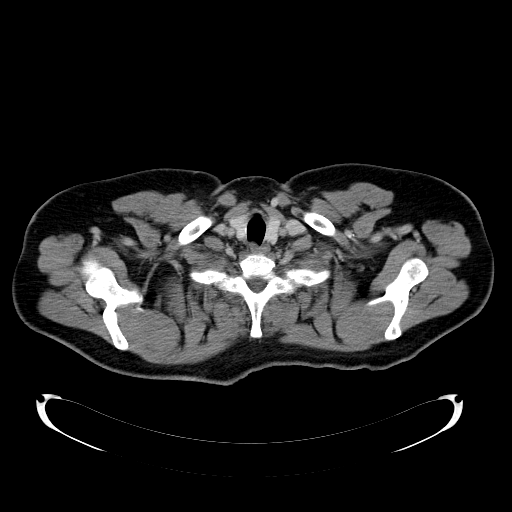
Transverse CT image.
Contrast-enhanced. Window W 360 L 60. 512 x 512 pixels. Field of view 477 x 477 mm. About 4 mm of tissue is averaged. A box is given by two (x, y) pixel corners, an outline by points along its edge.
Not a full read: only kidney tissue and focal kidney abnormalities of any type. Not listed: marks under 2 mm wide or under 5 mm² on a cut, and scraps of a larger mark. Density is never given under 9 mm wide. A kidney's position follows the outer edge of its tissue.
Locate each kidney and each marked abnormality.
This slice is about 25 cm above the level of the kidneys and shows no kidney.